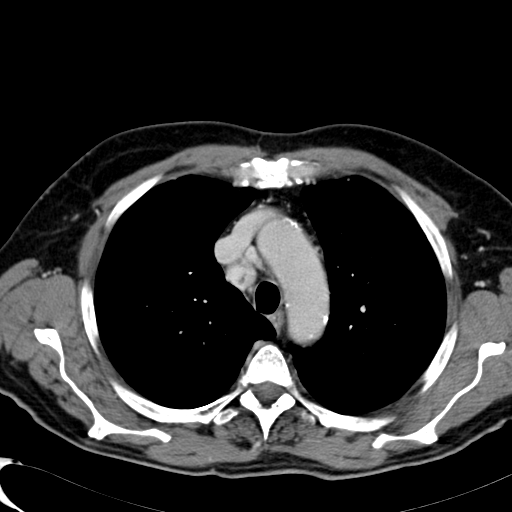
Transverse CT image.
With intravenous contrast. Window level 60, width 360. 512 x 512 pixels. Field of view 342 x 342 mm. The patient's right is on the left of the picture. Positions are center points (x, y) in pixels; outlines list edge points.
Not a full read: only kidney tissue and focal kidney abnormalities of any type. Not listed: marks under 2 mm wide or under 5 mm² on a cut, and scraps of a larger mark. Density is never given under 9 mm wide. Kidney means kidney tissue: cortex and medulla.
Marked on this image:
This slice is roughly 21 cm above the level of the kidneys and shows no kidney.